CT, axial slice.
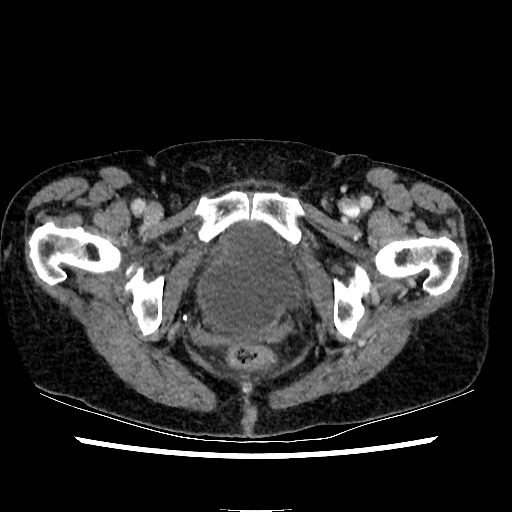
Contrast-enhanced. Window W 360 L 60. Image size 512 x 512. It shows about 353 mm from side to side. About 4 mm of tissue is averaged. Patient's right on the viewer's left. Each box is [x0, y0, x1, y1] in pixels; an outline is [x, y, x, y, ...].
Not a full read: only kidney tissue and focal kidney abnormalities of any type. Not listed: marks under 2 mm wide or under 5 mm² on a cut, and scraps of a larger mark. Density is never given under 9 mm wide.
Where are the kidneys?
The slice lies below the level of the kidneys, by roughly 17 cm; no kidney tissue is cut.
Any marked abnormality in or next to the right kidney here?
No.
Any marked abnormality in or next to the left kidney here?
No.